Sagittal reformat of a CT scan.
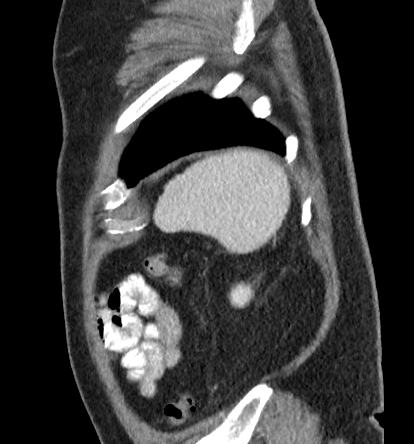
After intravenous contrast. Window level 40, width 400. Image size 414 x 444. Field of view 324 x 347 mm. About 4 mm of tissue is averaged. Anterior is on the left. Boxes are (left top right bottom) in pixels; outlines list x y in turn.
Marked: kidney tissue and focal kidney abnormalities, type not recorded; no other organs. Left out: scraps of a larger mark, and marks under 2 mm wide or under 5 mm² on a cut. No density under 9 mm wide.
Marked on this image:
Left kidney tissue: (231 283 254 307).
The left kidney shows no marked focal abnormality here.